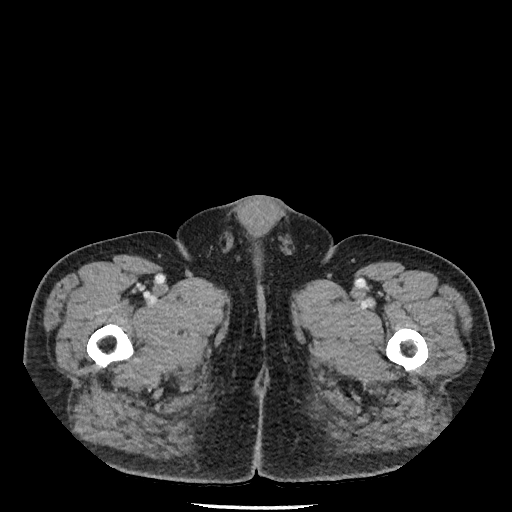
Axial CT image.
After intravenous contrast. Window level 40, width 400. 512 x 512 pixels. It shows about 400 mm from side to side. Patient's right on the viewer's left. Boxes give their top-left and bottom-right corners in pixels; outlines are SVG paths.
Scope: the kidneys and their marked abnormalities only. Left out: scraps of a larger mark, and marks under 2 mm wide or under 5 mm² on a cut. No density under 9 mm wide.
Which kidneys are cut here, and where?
This slice is about 24 cm below the level of the kidney and shows no kidney.
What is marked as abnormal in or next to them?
None.